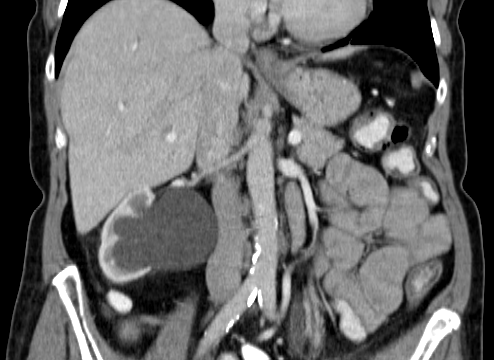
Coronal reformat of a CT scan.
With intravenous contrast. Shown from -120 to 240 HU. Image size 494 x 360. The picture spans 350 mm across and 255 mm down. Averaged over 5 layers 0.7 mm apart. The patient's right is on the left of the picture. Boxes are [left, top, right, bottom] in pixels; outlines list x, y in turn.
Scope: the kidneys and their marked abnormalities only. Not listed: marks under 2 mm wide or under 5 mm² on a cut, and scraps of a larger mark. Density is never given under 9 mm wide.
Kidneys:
The right renal parenchyma is at [97, 187, 157, 285]. The left kidney is not seen on this cut.
The right kidney shows no marked focal lesion here.